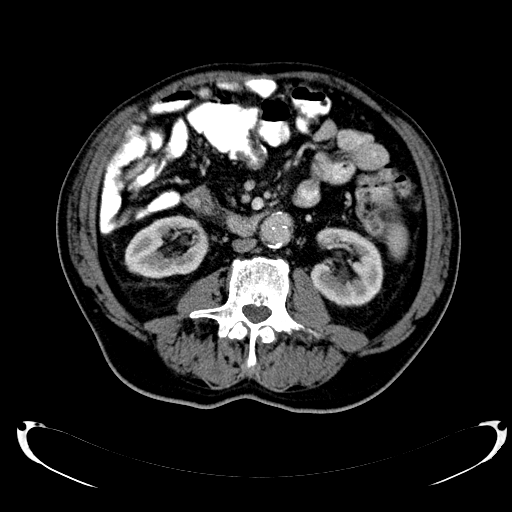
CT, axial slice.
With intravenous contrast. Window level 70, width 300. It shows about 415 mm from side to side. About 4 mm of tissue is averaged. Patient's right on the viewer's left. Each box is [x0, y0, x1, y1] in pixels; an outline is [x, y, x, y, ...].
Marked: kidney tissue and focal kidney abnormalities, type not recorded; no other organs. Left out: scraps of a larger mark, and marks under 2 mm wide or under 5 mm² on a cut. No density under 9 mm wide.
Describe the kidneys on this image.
Right kidney tissue: outline [175, 216, 185, 217, 195, 221, 199, 227, 199, 232, 193, 232, 193, 230, 175, 229, 166, 237, 162, 244, 162, 253, 165, 256, 169, 257, 178, 255, 188, 250, 204, 236, 207, 239, 207, 249, 201, 264, 191, 273, 175, 274, 162, 278, 148, 278, 129, 271, 126, 263, 126, 253, 133, 237, 154, 222]. Left kidney tissue: outline [326, 228, 348, 229, 349, 231, 358, 233, 360, 236, 368, 239, 371, 243, 373, 243, 375, 247, 378, 249, 382, 265, 382, 283, 378, 295, 376, 295, 373, 300, 366, 303, 365, 305, 339, 306, 336, 303, 328, 300, 325, 296, 323, 296, 313, 285, 311, 273, 312, 269, 317, 264, 328, 265, 333, 270, 334, 275, 338, 276, 343, 283, 344, 281, 352, 280, 358, 277, 352, 265, 354, 263, 357, 263, 360, 258, 359, 255, 351, 247, 335, 248, 329, 246, 327, 248, 322, 248, 320, 244, 317, 242, 317, 234], cut through its middle third.
The right kidney shows no marked focal lesion here.